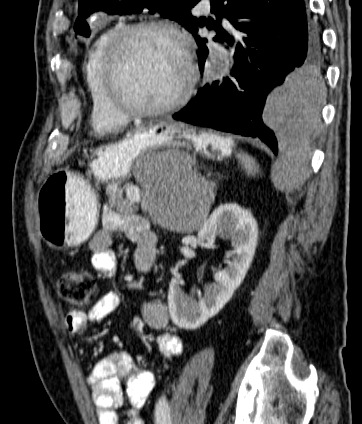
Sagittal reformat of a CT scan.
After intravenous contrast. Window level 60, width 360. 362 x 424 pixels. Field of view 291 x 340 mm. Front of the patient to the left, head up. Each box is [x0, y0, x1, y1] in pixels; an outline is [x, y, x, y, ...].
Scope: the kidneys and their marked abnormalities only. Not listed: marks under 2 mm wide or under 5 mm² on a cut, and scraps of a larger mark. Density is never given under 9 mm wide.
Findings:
Left kidney tissue: outline [231, 202, 236, 202, 243, 209, 250, 209, 258, 224, 258, 235, 256, 247, 253, 253, 253, 260, 244, 280, 233, 294, 231, 299, 217, 314, 196, 329, 186, 329, 184, 327, 178, 327, 173, 323, 168, 308, 168, 295, 171, 279, 175, 278, 177, 280, 180, 287, 189, 297, 192, 295, 197, 301, 199, 297, 204, 296, 204, 288, 214, 281, 217, 271, 220, 269, 224, 269, 228, 264, 231, 258, 231, 244, 221, 237, 197, 237, 197, 234, 207, 221, 211, 213, 220, 204, 229, 204].
No focal lesion is recorded in the left kidney on this cut.